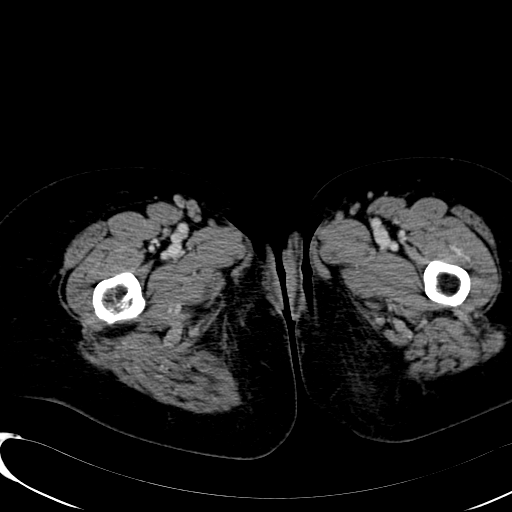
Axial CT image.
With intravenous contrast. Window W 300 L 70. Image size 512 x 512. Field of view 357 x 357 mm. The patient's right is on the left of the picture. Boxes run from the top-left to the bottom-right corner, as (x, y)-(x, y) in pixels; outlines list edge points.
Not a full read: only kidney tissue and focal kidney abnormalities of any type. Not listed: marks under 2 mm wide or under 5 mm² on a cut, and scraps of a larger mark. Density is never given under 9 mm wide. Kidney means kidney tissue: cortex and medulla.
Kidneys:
The slice lies below the level of the kidneys, by roughly 24 cm; no kidney tissue is cut.